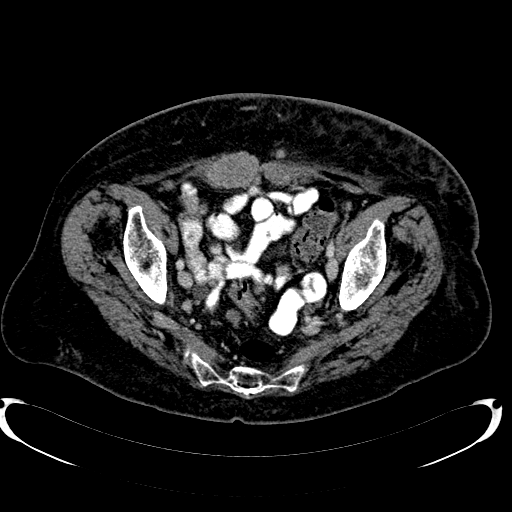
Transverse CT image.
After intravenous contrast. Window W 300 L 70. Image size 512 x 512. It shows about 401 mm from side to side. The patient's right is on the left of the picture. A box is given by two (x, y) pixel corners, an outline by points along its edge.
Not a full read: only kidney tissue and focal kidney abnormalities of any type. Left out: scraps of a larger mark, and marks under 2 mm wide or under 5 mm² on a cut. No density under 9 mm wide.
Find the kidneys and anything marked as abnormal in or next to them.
The slice lies below the level of the kidneys, by roughly 10 cm; no kidney tissue is cut.